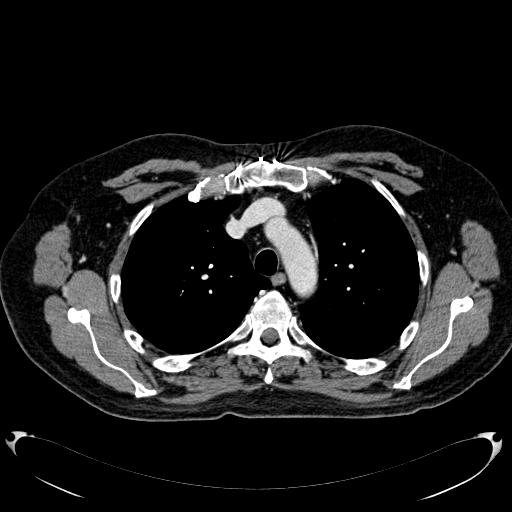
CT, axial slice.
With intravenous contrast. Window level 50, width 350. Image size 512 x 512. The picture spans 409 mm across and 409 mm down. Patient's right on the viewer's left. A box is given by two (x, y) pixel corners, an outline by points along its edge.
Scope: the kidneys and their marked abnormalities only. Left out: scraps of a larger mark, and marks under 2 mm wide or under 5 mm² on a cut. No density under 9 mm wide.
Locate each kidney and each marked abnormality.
The slice lies above the level of the kidneys, by about 18 cm; no kidney tissue is cut.